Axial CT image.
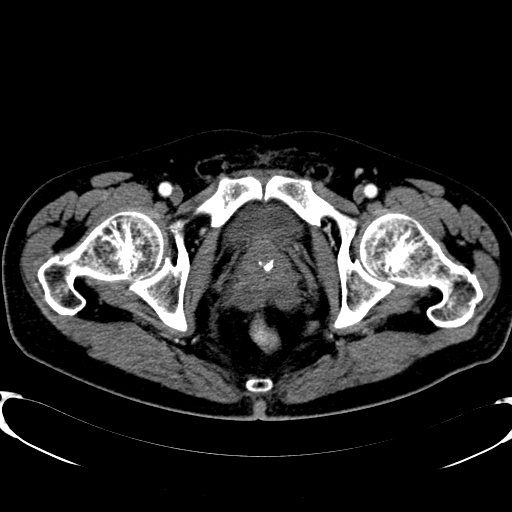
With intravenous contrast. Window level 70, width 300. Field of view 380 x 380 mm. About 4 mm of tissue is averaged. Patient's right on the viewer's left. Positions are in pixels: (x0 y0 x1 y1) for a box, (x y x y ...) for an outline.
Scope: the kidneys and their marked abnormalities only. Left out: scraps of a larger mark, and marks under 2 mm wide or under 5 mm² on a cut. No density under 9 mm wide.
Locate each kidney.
No kidney is on this slice, which lies about 21 cm below the level of the kidneys.
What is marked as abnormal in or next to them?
None.